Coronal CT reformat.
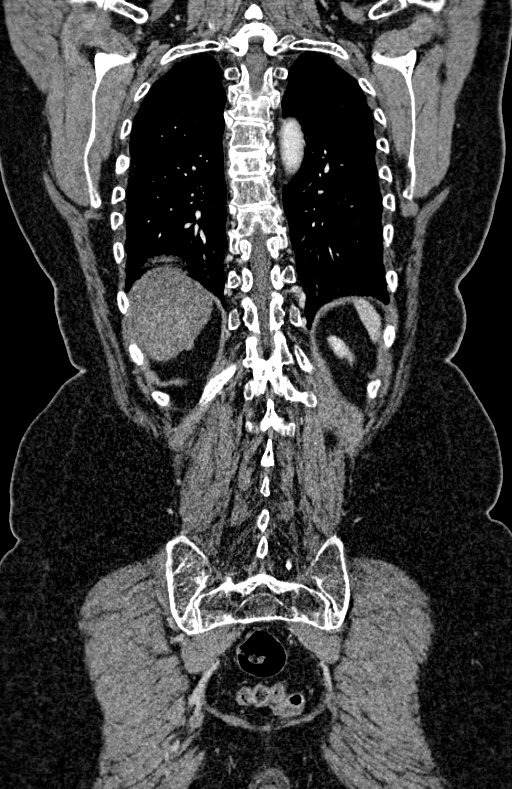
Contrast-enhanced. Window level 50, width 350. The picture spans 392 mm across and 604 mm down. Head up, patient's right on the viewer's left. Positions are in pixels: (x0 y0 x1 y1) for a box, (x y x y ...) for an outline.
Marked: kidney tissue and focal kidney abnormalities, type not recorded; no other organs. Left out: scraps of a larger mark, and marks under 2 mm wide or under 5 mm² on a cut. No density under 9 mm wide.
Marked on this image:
The right kidney is not seen on this cut. The left renal parenchyma is at (327 335 355 361).
No focal abnormality is recorded in the left kidney on this cut.